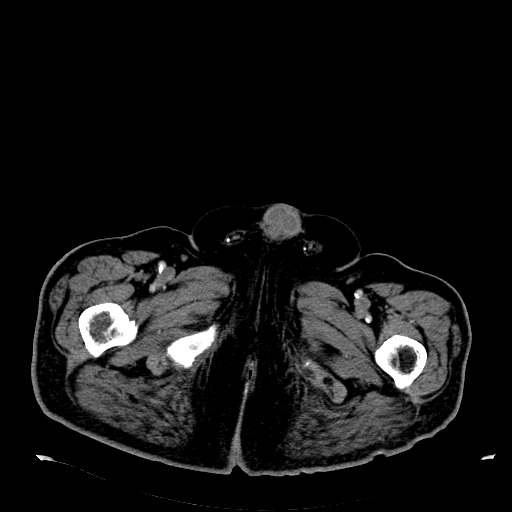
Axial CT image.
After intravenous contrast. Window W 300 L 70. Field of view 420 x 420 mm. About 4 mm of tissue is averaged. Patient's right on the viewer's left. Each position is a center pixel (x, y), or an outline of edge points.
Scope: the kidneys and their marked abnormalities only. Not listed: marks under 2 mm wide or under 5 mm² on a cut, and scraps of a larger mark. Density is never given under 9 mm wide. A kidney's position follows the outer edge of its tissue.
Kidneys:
No kidney is on this slice, which lies roughly 27 cm below the level of the kidneys.